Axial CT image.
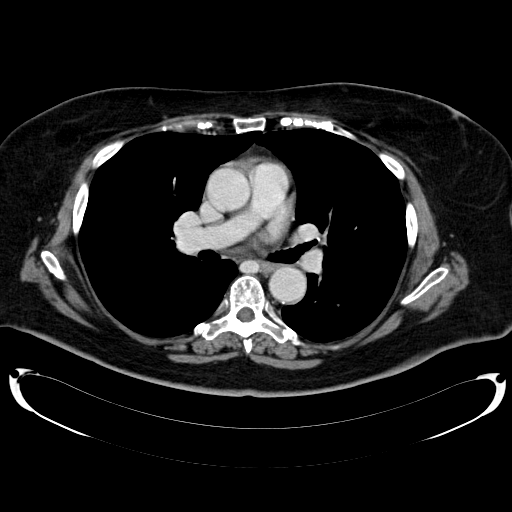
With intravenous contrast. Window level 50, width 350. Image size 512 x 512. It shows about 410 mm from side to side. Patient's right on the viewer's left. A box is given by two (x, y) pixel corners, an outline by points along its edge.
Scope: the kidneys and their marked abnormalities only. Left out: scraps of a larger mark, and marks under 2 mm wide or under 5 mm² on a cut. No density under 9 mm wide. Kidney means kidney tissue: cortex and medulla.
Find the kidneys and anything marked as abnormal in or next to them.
The slice lies above the level of the kidney, by roughly 20 cm; no kidney tissue is cut.